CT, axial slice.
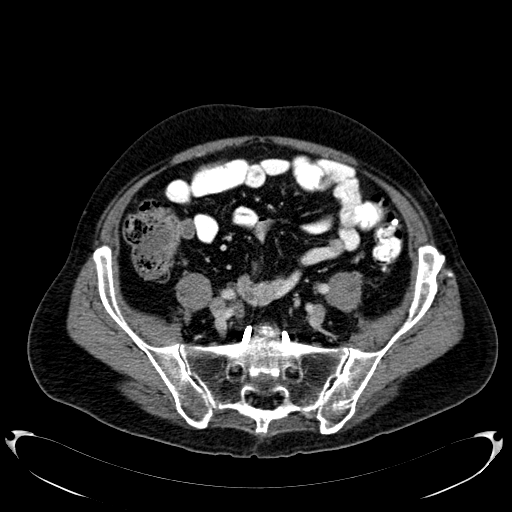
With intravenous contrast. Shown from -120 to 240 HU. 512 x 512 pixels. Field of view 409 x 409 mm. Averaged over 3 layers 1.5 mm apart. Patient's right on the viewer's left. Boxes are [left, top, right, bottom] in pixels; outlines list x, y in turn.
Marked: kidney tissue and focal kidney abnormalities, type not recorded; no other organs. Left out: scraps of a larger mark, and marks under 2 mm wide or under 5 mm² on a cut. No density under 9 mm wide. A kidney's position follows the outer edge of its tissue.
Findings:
The slice lies below the level of the kidneys, by roughly 9 cm; no kidney tissue is cut.